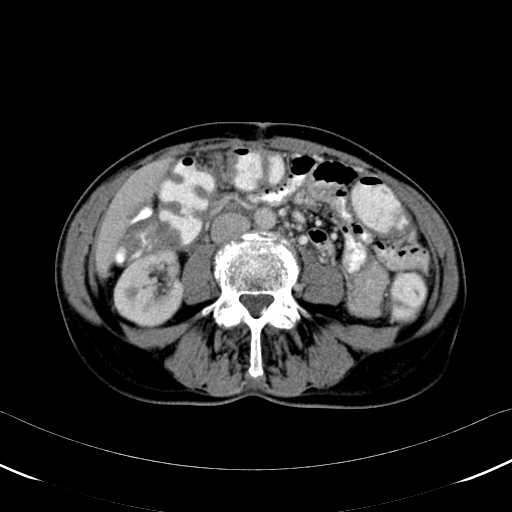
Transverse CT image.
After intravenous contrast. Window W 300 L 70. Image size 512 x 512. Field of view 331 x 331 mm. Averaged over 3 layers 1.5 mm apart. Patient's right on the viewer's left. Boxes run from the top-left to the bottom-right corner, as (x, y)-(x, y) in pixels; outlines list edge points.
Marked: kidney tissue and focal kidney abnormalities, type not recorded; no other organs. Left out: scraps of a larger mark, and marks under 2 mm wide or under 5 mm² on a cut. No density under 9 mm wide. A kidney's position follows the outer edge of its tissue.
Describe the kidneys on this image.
Right kidney tissue: (112, 247)-(185, 328). The left kidney ends at about this level.